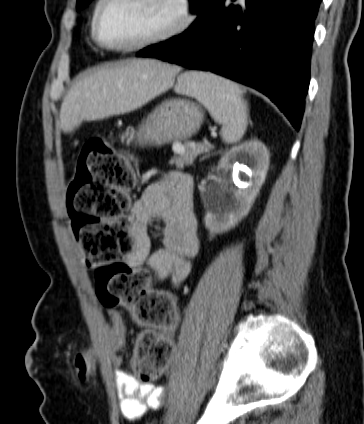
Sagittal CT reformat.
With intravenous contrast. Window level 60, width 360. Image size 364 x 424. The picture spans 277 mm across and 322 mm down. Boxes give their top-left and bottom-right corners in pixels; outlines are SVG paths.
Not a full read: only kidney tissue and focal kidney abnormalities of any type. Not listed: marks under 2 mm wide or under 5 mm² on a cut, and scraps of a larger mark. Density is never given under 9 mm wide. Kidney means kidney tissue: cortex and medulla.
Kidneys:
Left kidney tissue: x1=203 y1=137 x2=272 y2=236.
The left kidney shows no marked abnormality here.